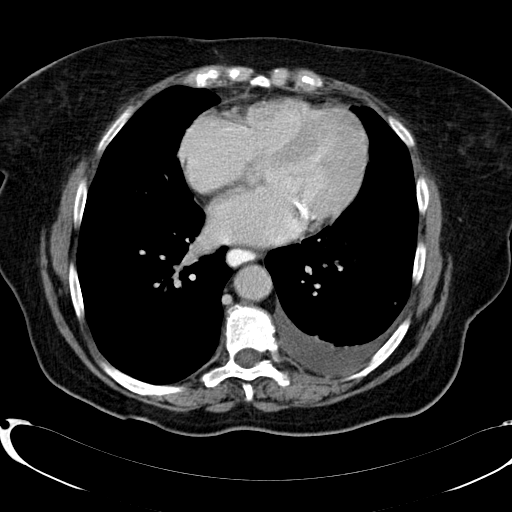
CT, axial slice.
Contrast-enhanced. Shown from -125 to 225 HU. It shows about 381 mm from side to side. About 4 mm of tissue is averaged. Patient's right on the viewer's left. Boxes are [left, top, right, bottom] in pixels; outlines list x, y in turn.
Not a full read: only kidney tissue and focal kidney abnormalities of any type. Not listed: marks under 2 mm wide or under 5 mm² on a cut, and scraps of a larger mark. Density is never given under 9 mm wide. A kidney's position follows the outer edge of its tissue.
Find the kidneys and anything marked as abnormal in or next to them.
This slice is about 8 cm above the level of the kidneys and shows no kidney.